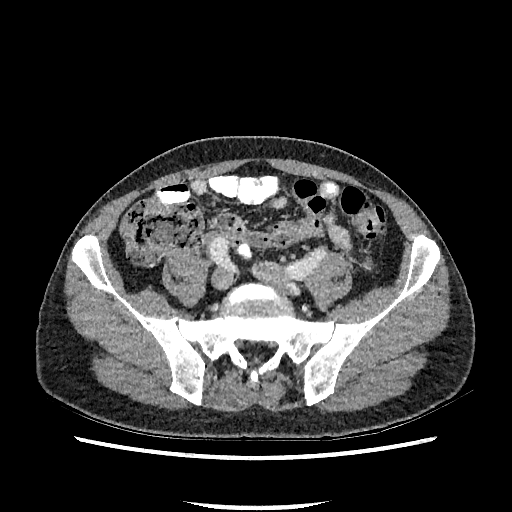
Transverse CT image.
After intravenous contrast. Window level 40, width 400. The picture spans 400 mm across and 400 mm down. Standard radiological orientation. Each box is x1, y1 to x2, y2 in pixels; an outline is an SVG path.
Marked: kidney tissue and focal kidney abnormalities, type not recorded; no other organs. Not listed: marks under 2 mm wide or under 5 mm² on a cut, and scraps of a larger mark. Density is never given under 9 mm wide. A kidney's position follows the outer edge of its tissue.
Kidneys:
No kidney is on this slice, which lies about 9 cm below the level of the kidneys.